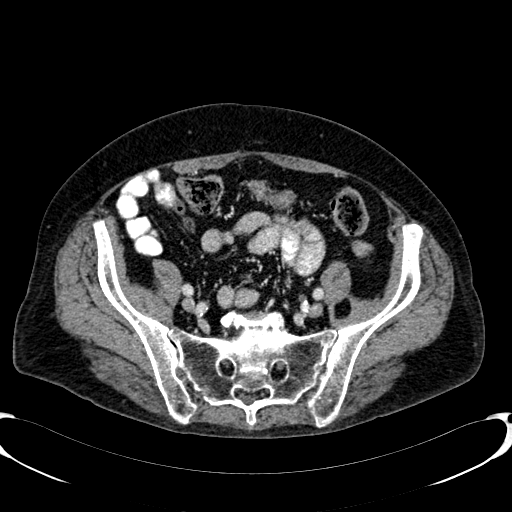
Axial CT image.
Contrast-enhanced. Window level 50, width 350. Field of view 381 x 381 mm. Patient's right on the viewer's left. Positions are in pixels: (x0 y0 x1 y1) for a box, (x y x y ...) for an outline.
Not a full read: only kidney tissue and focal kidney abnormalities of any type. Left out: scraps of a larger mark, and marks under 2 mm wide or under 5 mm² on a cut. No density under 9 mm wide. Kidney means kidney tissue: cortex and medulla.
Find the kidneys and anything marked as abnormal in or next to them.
This slice is about 5 cm below the level of the kidney and shows no kidney.